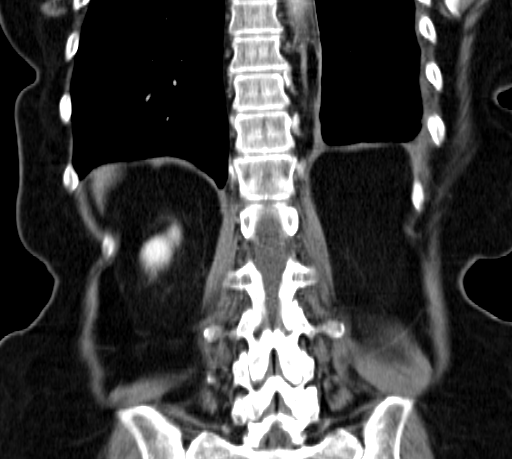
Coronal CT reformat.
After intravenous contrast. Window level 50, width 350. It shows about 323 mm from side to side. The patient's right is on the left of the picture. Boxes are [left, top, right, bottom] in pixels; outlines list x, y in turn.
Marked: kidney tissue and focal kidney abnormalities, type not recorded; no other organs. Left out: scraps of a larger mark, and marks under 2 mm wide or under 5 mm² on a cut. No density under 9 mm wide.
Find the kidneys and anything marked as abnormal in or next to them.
Right kidney tissue: outline [175, 232, 178, 234, 178, 237, 176, 241, 171, 246, 171, 249, 167, 260, 160, 265, 150, 264, 144, 257, 144, 249, 146, 245, 158, 237, 163, 237, 165, 239, 171, 233]. No left kidney on this image.
No lesion is recorded in the right kidney on this cut.